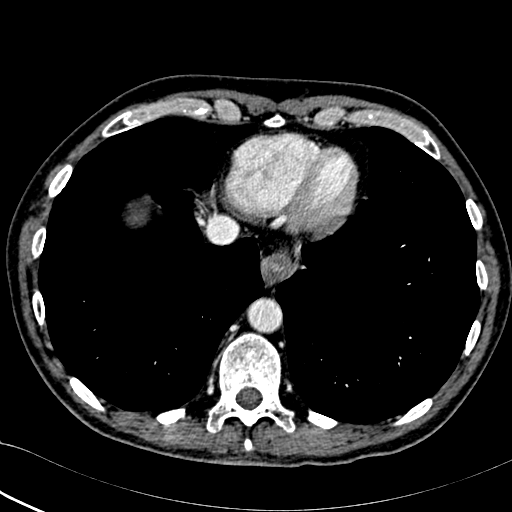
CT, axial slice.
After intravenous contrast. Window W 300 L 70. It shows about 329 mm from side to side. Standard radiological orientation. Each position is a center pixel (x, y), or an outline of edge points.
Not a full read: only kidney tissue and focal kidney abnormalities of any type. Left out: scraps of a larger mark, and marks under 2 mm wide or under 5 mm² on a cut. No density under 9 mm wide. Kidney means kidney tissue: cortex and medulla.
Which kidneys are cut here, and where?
This slice is about 5 cm above the level of the kidney and shows no kidney.
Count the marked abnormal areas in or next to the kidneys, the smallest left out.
None.